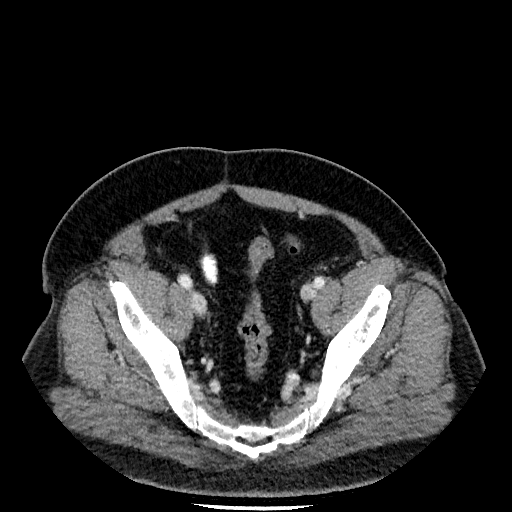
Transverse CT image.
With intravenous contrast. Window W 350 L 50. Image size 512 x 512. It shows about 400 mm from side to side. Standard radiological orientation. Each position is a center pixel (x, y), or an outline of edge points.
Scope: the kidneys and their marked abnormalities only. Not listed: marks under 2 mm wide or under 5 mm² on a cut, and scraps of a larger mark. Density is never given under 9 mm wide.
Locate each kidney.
This slice is roughly 11 cm below the level of the kidney and shows no kidney.
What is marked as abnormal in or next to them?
None.